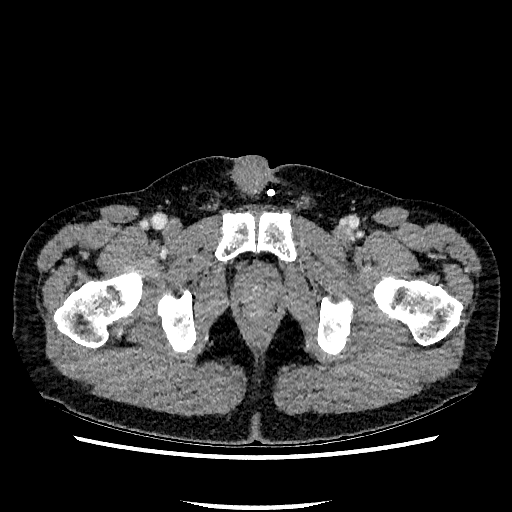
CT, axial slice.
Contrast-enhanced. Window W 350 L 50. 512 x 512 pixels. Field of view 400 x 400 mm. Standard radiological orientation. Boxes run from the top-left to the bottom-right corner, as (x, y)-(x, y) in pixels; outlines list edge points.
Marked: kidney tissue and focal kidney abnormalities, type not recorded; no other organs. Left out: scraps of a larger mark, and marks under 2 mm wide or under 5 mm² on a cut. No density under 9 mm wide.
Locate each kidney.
This slice is about 22 cm below the level of the kidneys and shows no kidney.
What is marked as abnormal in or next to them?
None.